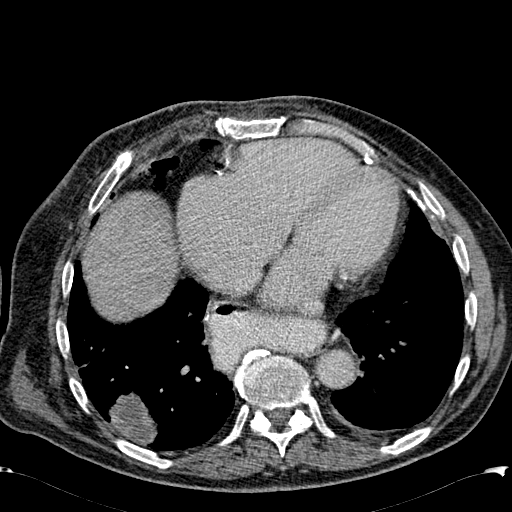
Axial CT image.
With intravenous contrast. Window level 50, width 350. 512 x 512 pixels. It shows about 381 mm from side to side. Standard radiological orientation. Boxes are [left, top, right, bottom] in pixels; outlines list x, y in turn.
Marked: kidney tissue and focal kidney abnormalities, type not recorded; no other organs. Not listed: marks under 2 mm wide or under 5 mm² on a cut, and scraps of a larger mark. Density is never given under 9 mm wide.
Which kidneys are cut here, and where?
This slice is roughly 7 cm above the level of the kidneys and shows no kidney.
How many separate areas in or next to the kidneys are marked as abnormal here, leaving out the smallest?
None.